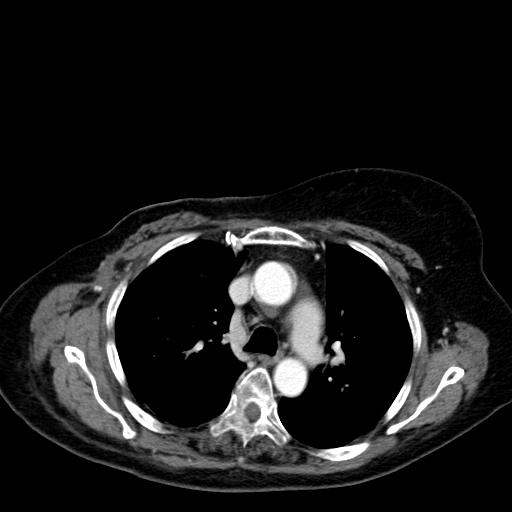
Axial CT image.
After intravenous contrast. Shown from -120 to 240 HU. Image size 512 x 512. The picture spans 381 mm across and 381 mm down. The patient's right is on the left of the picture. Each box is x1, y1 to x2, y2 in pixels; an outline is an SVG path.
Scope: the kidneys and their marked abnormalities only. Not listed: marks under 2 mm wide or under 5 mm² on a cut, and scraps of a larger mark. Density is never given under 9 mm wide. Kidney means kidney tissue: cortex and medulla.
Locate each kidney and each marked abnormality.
The slice lies above the level of the kidneys, by roughly 14 cm; no kidney tissue is cut.